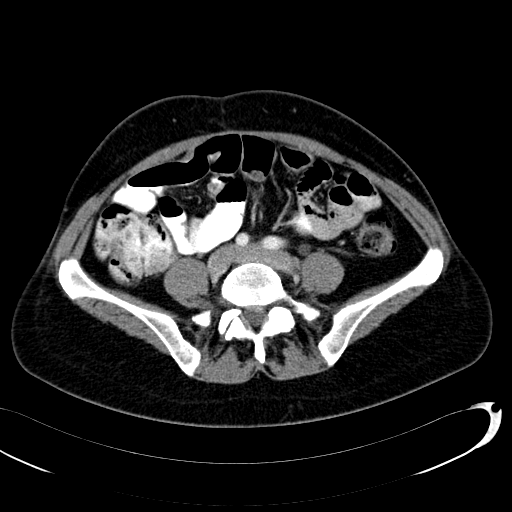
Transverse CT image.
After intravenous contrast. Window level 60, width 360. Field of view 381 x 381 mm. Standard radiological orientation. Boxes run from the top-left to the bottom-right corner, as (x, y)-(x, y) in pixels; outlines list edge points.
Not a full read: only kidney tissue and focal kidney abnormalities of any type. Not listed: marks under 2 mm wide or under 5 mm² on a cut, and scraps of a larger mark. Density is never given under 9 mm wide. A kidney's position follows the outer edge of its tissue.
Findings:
This slice is about 4 cm below the level of the kidneys and shows no kidney.